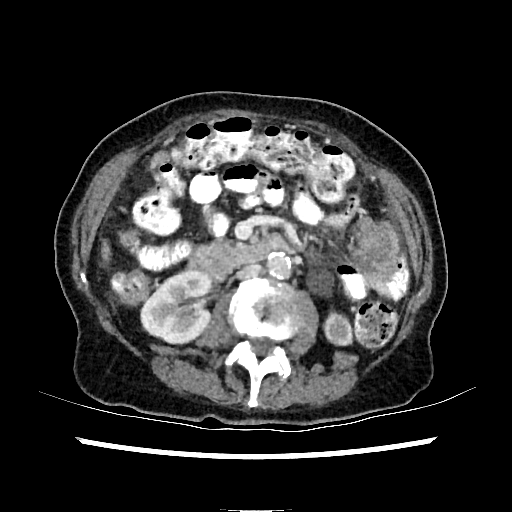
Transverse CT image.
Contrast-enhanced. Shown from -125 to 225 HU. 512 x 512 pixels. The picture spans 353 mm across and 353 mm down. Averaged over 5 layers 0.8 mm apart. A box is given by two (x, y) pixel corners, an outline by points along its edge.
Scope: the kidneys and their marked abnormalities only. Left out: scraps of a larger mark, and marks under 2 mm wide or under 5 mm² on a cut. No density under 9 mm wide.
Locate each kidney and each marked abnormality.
The right renal parenchyma is at (139, 271)-(211, 345). The left renal parenchyma is at (324, 314)-(353, 347), at the level of its lower pole.
No focal abnormality is marked in either kidney on this image.